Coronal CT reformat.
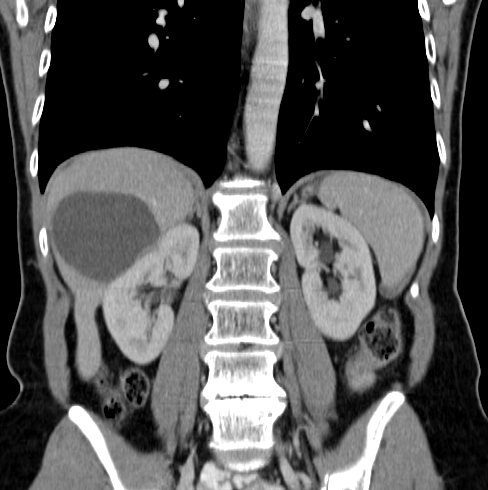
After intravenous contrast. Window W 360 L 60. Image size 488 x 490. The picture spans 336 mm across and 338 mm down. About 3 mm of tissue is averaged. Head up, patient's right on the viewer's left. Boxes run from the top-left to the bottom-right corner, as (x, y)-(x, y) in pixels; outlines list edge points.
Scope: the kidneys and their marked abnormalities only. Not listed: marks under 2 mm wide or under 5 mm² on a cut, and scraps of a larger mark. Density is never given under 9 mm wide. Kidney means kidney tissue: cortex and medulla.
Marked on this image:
Right kidney (101, 223)-(201, 366). Left kidney tissue: (288, 203)-(378, 343).
No lesion is recorded in either kidney on this cut.